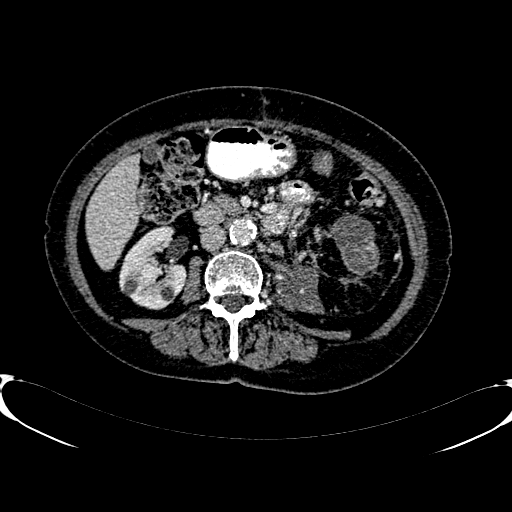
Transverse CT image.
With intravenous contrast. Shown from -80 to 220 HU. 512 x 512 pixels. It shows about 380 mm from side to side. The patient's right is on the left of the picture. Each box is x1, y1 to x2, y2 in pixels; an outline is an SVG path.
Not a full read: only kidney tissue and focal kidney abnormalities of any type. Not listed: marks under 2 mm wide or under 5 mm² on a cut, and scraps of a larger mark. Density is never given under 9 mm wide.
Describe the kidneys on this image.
Right kidney tissue: outline M166 226H170L174 229L172 240L171 242H164L162 245V249L152 254L151 258L154 261L150 262L159 269V275L156 279V281L159 282L160 280L165 278L167 271L171 265H181L185 268L186 280L181 292L175 297L174 291L170 286H164L162 288L160 292L162 297L170 302L164 309H147L145 306L136 303L129 295L136 290L138 286V282L134 279L127 280L124 287L121 288L119 287V274L121 273V268L123 267L125 256L131 250L133 245L141 237L145 236L151 230L165 228Z; the slice crosses its middle third. There is no left kidney.
| Finding and side | Description | Size on this cut | Attenuation | Position |
|---|---|---|---|---|
| focal lesion, right kidney | posterolateral part | 14 by 11 mm | attenuation near 25 HU, darker than the nearby kidney tissue (about 130 HU) | x1=121 y1=278 x2=139 y2=296 |
| focal lesion, right kidney | posteromedial part | 13 by 10 mm | attenuation near 5 HU, close to water in density | x1=159 y1=285 x2=176 y2=303 |